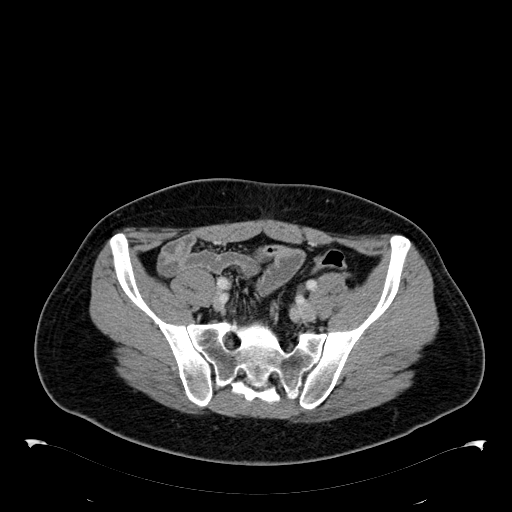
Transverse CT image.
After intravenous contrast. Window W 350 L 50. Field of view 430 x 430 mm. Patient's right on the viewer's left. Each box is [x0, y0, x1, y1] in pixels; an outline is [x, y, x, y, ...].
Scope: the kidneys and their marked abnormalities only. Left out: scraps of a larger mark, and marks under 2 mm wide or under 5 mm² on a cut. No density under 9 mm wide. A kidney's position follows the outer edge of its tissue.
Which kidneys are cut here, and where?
No kidney is on this slice, which lies roughly 11 cm below the level of the kidneys.
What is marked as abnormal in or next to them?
None.